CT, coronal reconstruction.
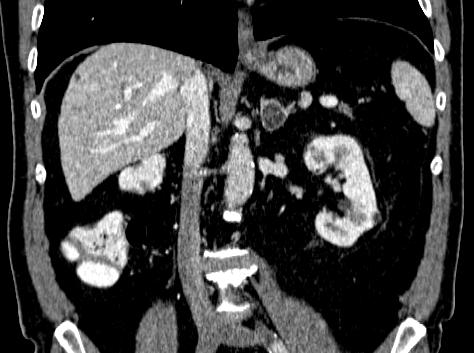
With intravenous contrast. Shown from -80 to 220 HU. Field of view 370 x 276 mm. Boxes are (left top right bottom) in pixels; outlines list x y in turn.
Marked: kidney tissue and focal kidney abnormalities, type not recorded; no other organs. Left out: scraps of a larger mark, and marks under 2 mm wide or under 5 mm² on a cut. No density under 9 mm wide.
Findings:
There is no right kidney. Left kidney tissue: outline (339 133 352 136 360 144 362 148 363 158 365 160 371 181 374 186 377 208 380 211 379 213 376 211 373 214 377 219 381 219 376 227 368 229 357 239 356 242 350 246 339 246 337 244 332 244 329 240 325 240 322 236 320 236 316 228 316 216 322 210 333 215 337 215 338 217 341 217 344 214 344 208 348 204 348 199 344 190 344 183 346 179 342 172 333 165 331 165 329 167 321 167 316 171 309 171 305 163 306 148 316 136 333 136).
[{"finding": "abnormality", "kidney": "left", "notes": "seen only at its margin on this cut", "location": "(372 210 383 220)"}]